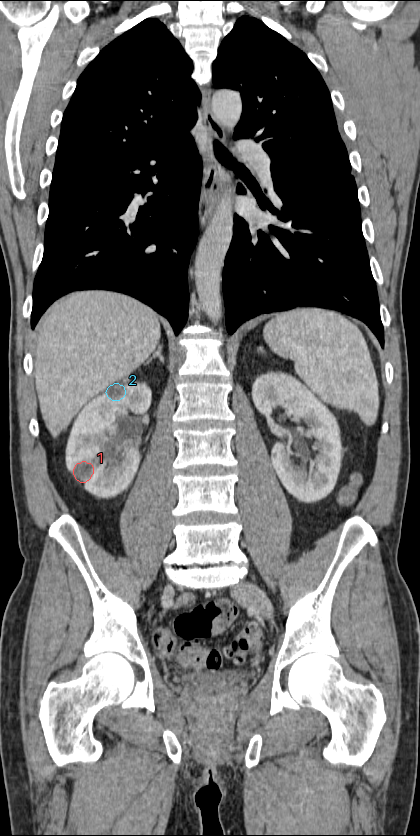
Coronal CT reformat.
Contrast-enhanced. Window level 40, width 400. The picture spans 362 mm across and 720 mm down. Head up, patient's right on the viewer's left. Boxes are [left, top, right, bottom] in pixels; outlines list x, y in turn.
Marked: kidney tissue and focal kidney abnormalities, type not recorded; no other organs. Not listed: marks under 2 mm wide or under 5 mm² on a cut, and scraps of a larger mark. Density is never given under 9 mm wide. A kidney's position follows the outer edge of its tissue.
Right kidney tissue: outline [136, 383, 144, 383, 151, 390, 151, 402, 149, 409, 143, 416, 139, 416, 129, 409, 120, 409, 117, 411, 119, 413, 117, 419, 117, 432, 115, 436, 116, 440, 109, 441, 107, 444, 104, 445, 108, 448, 113, 449, 131, 439, 140, 438, 137, 472, 129, 486, 120, 495, 110, 500, 103, 500, 101, 498, 97, 498, 94, 496, 84, 487, 83, 481, 85, 481, 92, 472, 92, 468, 90, 465, 83, 463, 77, 466, 75, 470, 75, 474, 80, 482, 74, 479, 74, 477, 68, 470, 67, 442, 70, 437, 71, 430, 75, 421, 87, 404, 96, 397, 102, 395, 104, 392, 107, 392, 109, 396, 113, 399, 119, 399, 124, 394, 124, 385, 133, 385]. The left renal parenchyma is at [251, 371, 344, 505].
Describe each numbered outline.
1. Focal abnormality of the right kidney, lateral lower pole, 16 x 15 mm, mean about 25 HU, lower than the kidney tissue beside it (about 115 HU).
2. Focal abnormality of the right kidney, 14 x 12 mm, about 25 HU inside, lower than the kidney tissue beside it (about 110 HU).